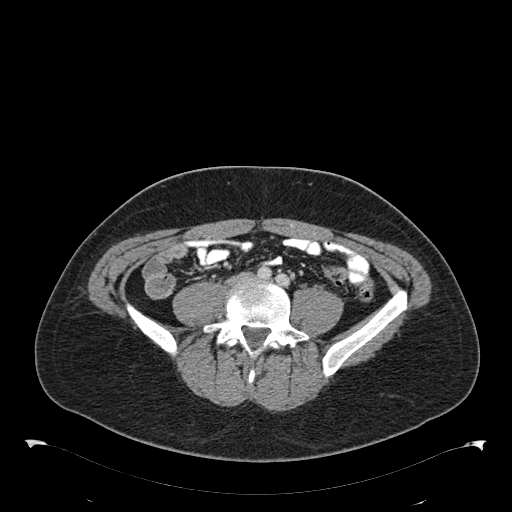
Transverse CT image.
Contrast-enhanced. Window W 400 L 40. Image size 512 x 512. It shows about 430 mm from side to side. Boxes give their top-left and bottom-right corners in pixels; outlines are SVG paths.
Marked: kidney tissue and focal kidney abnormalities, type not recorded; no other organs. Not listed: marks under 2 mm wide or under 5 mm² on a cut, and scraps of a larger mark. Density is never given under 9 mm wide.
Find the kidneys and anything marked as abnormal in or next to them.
The slice lies below the level of the kidneys, by about 6 cm; no kidney tissue is cut.